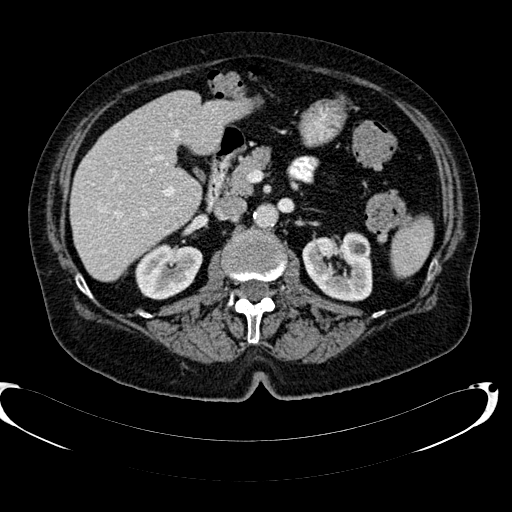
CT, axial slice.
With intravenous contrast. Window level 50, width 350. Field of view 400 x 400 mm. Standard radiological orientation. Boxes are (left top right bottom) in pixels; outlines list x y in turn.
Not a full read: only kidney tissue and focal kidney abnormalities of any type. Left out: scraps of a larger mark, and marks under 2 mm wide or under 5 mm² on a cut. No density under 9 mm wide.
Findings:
Right kidney (135 242 205 302); the slice crosses its upper pole. Left kidney (300 231 374 303).
11 x 10 mm abnormality of the left kidney, anterolateral part, at (352 241 367 256); mean about 15 HU, close to water in density, darker than the nearby kidney tissue (about 150 HU).
No focal abnormality is marked in the right kidney on this image.